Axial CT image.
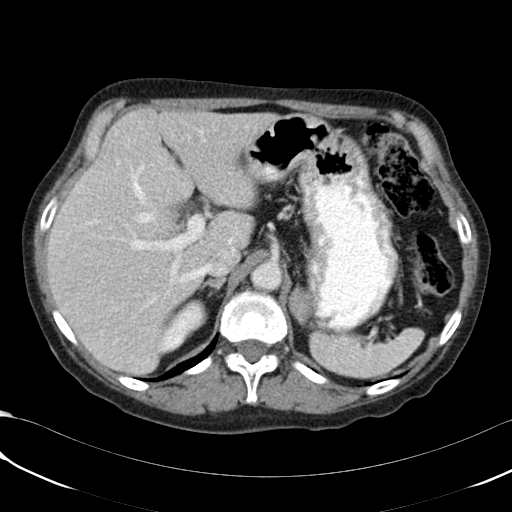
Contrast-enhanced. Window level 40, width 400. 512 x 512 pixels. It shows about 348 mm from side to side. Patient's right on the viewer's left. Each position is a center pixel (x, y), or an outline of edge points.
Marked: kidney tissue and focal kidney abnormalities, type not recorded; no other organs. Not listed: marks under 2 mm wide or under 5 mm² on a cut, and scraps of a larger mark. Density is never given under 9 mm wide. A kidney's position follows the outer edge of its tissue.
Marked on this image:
Right kidney tissue: outline (190, 302) (200, 302) (202, 305) (204, 311) (204, 322) (202, 326) (198, 330) (190, 333) (187, 336) (184, 343) (175, 350) (162, 352) (159, 349) (159, 342) (168, 323) (176, 316) (177, 313) (180, 312), at the level of its upper pole. The left kidney is not seen on this cut.
No lesion is recorded in the right kidney on this cut.